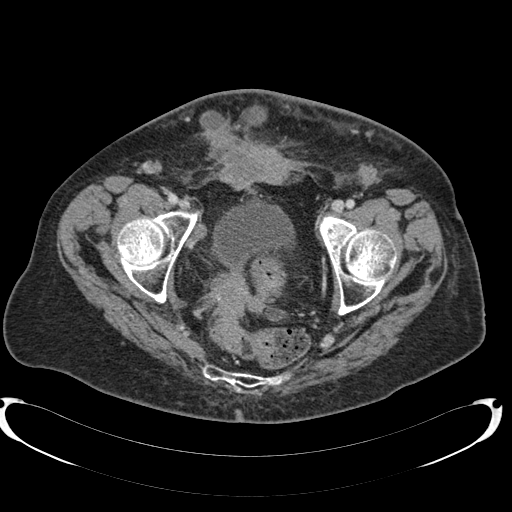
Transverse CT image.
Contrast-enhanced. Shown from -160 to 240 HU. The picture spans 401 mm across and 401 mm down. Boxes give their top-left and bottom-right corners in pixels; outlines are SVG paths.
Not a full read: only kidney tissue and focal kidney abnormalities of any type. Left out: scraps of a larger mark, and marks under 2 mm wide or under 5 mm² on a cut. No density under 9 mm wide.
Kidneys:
The slice lies below the level of the kidneys, by roughly 12 cm; no kidney tissue is cut.